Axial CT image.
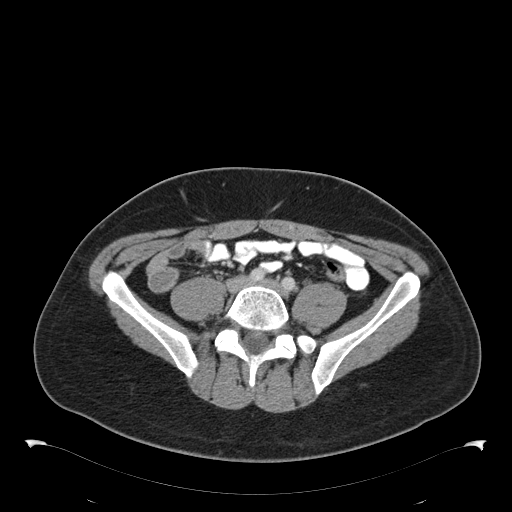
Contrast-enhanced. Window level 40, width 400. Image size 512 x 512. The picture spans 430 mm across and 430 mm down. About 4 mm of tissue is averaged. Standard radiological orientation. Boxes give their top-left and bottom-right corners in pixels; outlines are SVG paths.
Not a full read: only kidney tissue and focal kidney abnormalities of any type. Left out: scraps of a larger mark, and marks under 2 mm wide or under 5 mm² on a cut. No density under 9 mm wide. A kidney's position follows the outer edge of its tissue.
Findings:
No kidney is on this slice, which lies about 7 cm below the level of the kidneys.